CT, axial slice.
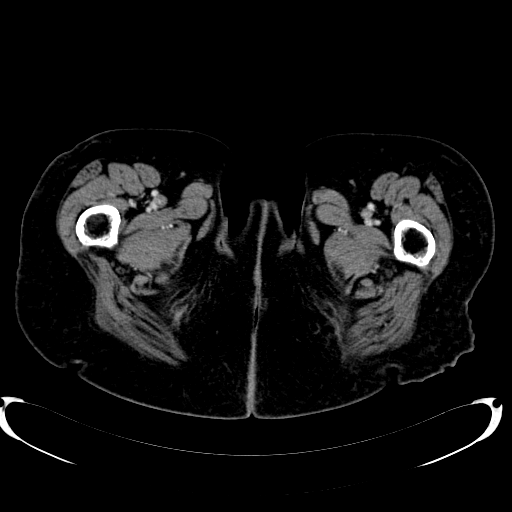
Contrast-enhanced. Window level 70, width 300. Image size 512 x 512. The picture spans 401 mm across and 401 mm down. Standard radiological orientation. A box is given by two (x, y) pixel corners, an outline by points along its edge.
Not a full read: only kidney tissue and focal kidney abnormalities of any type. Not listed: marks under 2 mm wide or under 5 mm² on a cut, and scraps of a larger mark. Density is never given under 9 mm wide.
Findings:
No kidney is on this slice, which lies roughly 21 cm below the level of the kidneys.